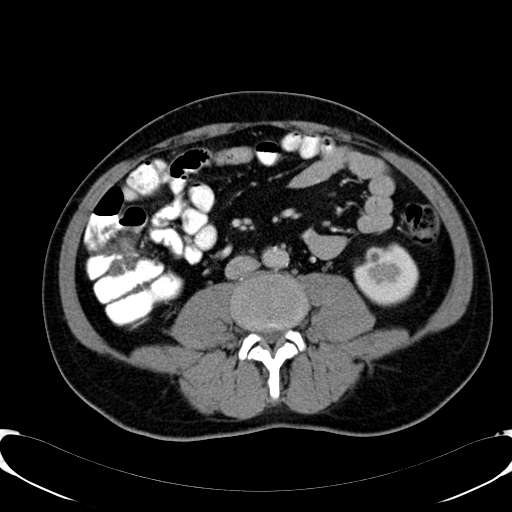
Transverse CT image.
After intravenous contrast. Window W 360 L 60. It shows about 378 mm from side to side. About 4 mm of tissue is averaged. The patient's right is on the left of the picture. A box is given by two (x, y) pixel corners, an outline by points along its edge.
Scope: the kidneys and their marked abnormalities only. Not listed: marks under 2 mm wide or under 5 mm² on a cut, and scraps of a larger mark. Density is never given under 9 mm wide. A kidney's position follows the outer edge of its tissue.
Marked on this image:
The right kidney is not seen on this cut. Left kidney tissue: outline (393, 244) (400, 245) (412, 257) (414, 263) (416, 264) (417, 270) (419, 271) (419, 279) (417, 280) (416, 286) (414, 287) (412, 293) (408, 298) (403, 299) (400, 302) (392, 303) (391, 305) (381, 305) (380, 303) (372, 301) (360, 290) (358, 284) (356, 283) (355, 268) (358, 265) (367, 262) (366, 256) (368, 249) (372, 247) (385, 249), at the level of its lower pole.
Focal abnormality of the left kidney, at (371, 253)-(379, 262); only its edge is cut here.